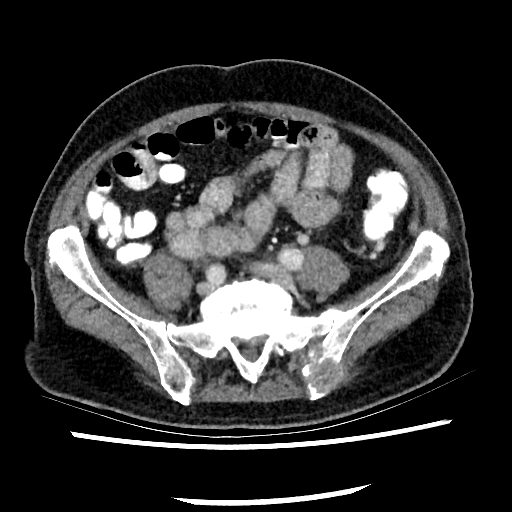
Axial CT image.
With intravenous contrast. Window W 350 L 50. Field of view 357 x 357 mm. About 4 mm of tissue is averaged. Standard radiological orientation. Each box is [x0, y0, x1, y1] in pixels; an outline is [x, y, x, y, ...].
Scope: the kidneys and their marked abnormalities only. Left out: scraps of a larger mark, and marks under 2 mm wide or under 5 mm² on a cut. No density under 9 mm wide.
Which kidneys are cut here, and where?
The slice lies below the level of the kidneys, by less than 3 cm; no kidney tissue is cut.
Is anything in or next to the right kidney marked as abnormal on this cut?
No.
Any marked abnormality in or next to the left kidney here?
No.